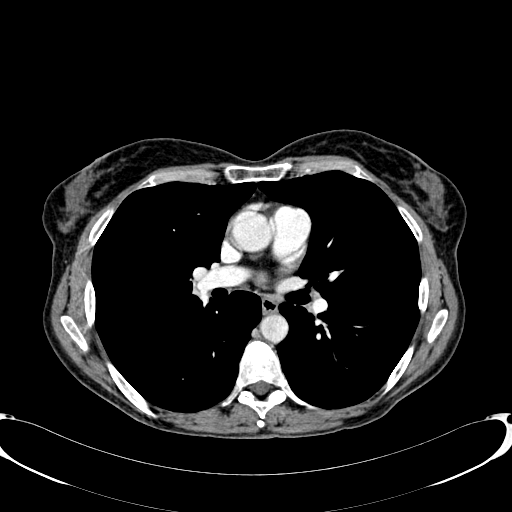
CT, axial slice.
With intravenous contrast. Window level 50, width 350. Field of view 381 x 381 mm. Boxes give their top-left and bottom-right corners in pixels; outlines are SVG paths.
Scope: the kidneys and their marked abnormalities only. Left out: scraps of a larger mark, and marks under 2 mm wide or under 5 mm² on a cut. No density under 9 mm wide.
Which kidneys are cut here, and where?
No kidney is on this slice, which lies roughly 14 cm above the level of the kidneys.
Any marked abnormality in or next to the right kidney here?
No.
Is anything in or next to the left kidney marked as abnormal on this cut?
No.